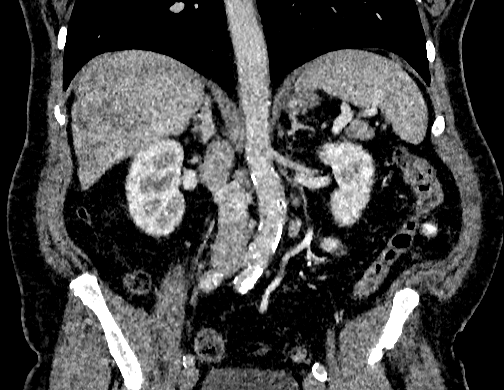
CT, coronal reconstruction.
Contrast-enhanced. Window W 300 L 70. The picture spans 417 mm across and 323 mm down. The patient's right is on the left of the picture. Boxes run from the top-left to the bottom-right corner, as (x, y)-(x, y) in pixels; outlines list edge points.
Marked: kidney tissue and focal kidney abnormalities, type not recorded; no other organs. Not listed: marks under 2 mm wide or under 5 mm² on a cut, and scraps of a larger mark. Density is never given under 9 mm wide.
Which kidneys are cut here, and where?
The right renal parenchyma is at (125, 138)-(186, 239). Left kidney tissue: (318, 142)-(375, 227).
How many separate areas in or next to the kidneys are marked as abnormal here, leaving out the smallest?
None.
No focal lesion is recorded in either kidney on this cut.